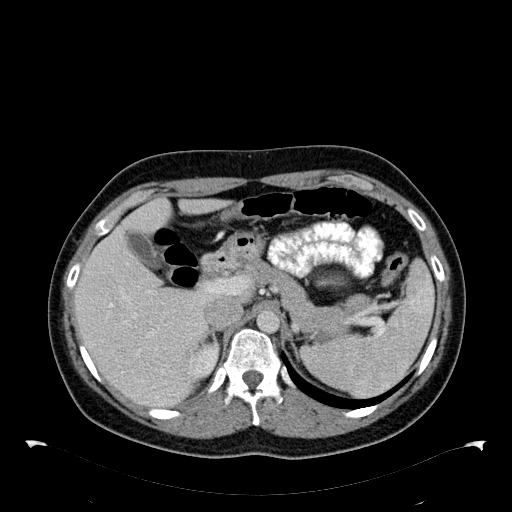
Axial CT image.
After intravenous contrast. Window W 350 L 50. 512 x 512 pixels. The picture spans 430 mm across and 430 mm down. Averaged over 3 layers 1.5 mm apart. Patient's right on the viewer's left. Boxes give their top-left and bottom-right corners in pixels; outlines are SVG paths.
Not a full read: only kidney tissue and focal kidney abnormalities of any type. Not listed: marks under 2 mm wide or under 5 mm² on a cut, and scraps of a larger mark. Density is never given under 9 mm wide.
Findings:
Right kidney tissue: x1=187 y1=342 x2=220 y2=381, at the level of its upper pole. The left kidney is not seen on this cut.
The right kidney shows no marked abnormality here.